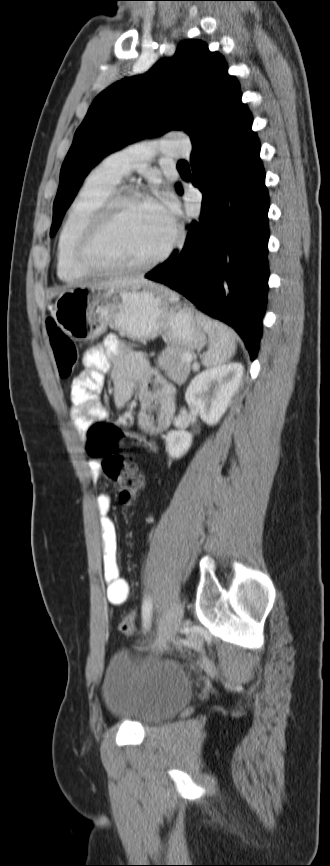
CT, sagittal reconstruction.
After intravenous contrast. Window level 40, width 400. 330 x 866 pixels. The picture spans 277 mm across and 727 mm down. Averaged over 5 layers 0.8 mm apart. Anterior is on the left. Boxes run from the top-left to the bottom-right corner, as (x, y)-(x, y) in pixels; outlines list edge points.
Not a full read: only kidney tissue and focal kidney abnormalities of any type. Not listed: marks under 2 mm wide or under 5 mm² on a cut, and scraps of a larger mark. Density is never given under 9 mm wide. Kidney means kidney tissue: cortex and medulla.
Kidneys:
Left kidney tissue: in two parts, outline (173, 430) (185, 430) (189, 432) (192, 436) (191, 446) (179, 458) (171, 458) (167, 452) (167, 443) (166, 442) (167, 436) (168, 433) and outline (230, 363) (240, 363) (243, 366) (244, 374) (241, 383) (231, 400) (229, 408) (222, 419) (217, 424) (207, 425) (200, 419) (192, 409) (188, 407) (186, 402) (187, 389) (194, 378) (200, 373) (202, 373) (205, 370) (214, 369).
No lesion is recorded in the left kidney on this cut.